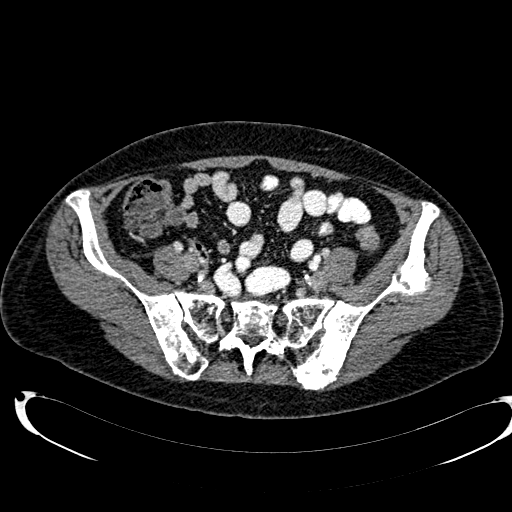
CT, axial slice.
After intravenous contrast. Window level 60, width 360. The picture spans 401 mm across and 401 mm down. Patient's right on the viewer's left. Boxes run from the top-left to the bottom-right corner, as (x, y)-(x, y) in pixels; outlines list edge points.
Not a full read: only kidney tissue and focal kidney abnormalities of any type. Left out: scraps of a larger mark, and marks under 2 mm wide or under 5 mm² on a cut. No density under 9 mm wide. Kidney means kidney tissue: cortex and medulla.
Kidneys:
No kidney is on this slice, which lies roughly 5 cm below the level of the kidneys.